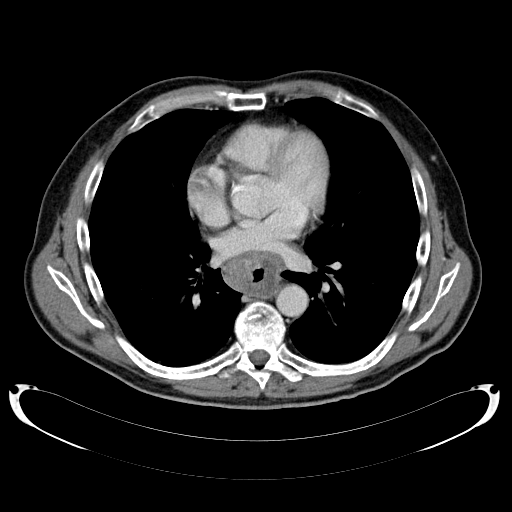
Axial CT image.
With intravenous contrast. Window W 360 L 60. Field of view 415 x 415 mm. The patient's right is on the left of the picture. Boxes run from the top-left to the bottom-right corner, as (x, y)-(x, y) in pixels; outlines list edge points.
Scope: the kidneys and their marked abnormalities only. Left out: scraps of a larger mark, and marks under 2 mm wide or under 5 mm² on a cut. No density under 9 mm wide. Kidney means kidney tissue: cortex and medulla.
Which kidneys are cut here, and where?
No kidney is on this slice, which lies about 11 cm above the level of the kidneys.
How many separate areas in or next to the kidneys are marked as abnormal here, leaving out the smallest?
None.